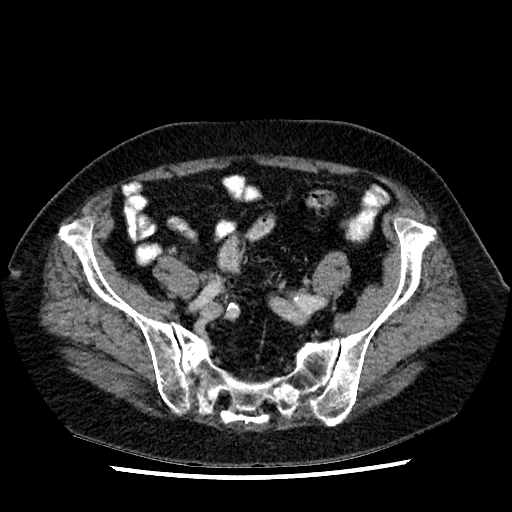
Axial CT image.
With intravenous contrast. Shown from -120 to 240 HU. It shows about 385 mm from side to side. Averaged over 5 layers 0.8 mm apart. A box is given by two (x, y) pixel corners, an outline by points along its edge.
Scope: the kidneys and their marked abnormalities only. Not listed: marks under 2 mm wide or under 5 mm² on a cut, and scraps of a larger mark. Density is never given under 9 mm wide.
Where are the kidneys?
The slice lies below the level of the kidneys, by about 9 cm; no kidney tissue is cut.
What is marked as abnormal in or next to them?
None.